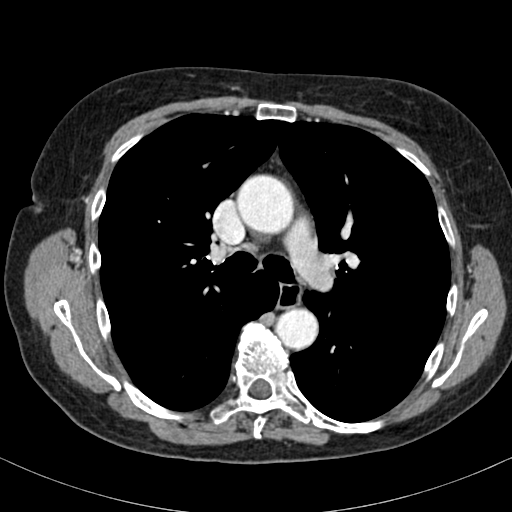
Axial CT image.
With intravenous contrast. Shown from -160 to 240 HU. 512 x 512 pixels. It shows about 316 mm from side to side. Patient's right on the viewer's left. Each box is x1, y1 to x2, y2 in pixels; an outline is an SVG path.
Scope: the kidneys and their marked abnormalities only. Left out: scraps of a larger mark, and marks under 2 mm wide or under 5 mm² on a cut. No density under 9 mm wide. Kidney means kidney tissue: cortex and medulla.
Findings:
No kidney is on this slice, which lies about 10 cm above the level of the kidneys.